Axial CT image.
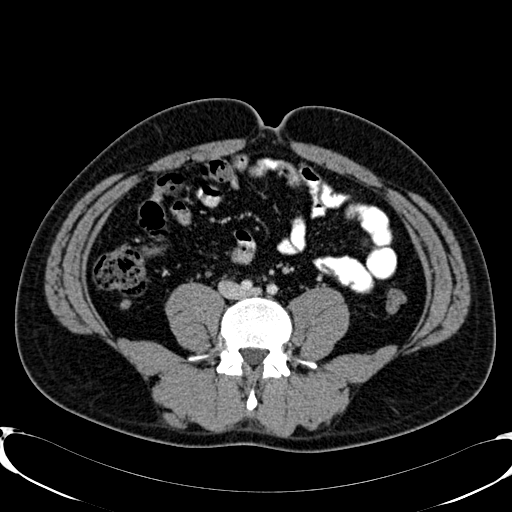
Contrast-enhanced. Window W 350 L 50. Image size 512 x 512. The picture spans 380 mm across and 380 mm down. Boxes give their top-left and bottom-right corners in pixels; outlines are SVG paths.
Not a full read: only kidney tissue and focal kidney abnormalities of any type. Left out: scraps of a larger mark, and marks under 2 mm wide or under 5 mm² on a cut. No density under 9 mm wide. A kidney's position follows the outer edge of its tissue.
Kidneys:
No kidney is on this slice, which lies about 6 cm below the level of the kidneys.